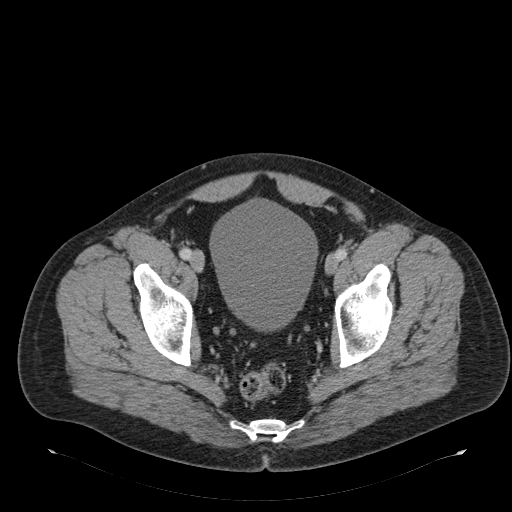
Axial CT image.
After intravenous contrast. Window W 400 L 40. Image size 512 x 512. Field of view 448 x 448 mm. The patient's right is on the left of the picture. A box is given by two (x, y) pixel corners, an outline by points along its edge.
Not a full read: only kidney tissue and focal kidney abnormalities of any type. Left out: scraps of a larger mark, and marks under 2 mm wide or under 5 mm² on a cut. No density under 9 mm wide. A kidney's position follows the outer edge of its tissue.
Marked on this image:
This slice is roughly 18 cm below the level of the kidneys and shows no kidney.